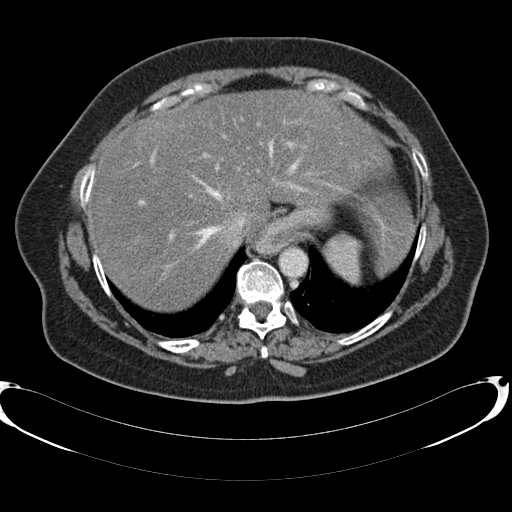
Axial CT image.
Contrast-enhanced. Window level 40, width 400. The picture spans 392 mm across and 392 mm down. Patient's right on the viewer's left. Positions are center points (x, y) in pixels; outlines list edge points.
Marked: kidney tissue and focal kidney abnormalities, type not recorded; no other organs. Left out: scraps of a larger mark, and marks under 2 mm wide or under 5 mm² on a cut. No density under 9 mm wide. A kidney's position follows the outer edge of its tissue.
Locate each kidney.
The slice lies above the level of the kidneys, by roughly 4 cm; no kidney tissue is cut.
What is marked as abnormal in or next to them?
None.